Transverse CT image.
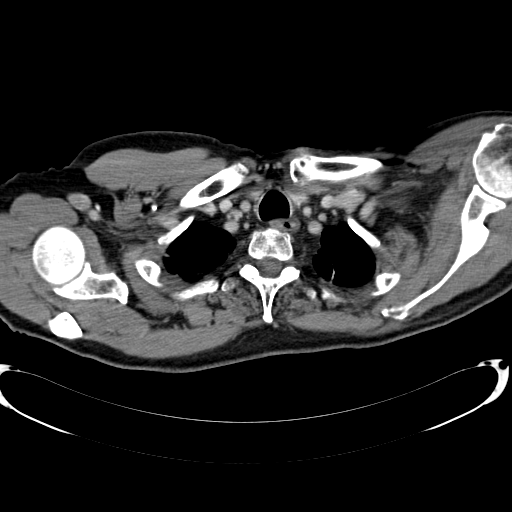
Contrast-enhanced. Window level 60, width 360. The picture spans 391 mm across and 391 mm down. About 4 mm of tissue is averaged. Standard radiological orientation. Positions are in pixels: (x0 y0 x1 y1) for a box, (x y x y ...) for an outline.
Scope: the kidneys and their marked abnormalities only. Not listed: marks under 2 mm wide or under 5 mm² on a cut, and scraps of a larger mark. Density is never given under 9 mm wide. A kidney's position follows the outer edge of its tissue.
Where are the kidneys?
The slice lies above the level of the kidneys, by roughly 28 cm; no kidney tissue is cut.
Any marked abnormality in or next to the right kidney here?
No.
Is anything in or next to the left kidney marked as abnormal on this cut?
No.